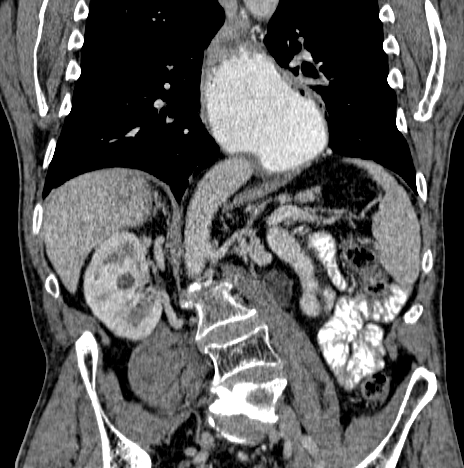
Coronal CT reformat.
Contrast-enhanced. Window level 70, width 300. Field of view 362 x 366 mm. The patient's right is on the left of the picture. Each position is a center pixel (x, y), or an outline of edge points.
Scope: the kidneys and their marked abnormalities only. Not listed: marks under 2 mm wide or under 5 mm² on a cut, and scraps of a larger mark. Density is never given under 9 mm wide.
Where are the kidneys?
Right kidney tissue: outline (128, 233) (136, 236) (140, 240) (145, 239) (147, 241) (147, 271) (143, 274) (144, 276) (141, 278) (141, 281) (143, 283) (143, 290) (149, 294) (161, 296) (164, 300) (162, 305) (161, 317) (157, 326) (150, 336) (147, 338) (143, 338) (141, 340) (129, 340) (127, 338) (119, 338) (116, 336) (93, 314) (91, 309) (88, 307) (88, 304) (84, 297) (84, 275) (86, 273) (88, 265) (92, 260) (93, 254) (98, 246) (103, 244) (106, 240). Left kidney tissue: outline (274, 228) (282, 229) (291, 238) (296, 240) (299, 248) (311, 259) (314, 265) (314, 272) (312, 275) (317, 282) (316, 299) (319, 304) (319, 311) (315, 315) (307, 315) (302, 309) (301, 300) (302, 296) (305, 294) (305, 289) (303, 288) (302, 280) (296, 272) (296, 270) (286, 261) (283, 261) (277, 254) (274, 253) (267, 243) (267, 233).
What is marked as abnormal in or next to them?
No focal abnormality is marked in either kidney on this image.